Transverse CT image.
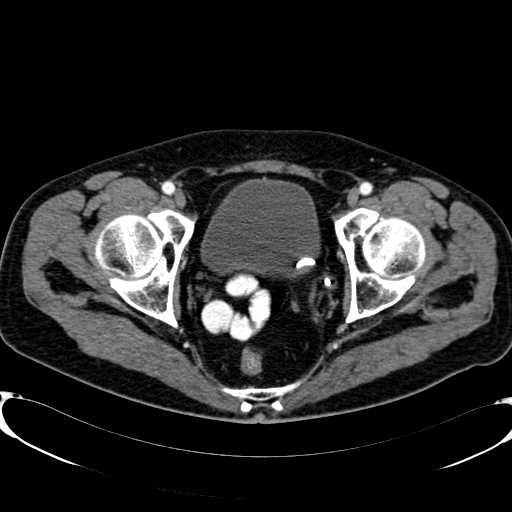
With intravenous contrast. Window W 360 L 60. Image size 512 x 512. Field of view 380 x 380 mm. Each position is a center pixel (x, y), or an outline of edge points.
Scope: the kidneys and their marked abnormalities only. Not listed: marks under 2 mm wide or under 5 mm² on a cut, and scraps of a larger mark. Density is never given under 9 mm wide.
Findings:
The slice lies below the level of the kidneys, by roughly 18 cm; no kidney tissue is cut.